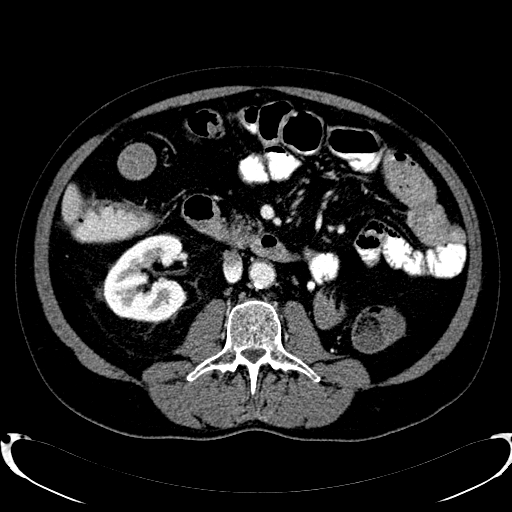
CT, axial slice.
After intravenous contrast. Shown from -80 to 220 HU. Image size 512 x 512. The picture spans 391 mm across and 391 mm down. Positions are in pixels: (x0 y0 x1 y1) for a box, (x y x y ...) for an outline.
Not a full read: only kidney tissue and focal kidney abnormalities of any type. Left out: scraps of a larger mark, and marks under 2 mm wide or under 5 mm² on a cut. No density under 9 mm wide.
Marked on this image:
Right kidney (103 234 189 324); the slice crosses its middle third. The left kidney is absent.